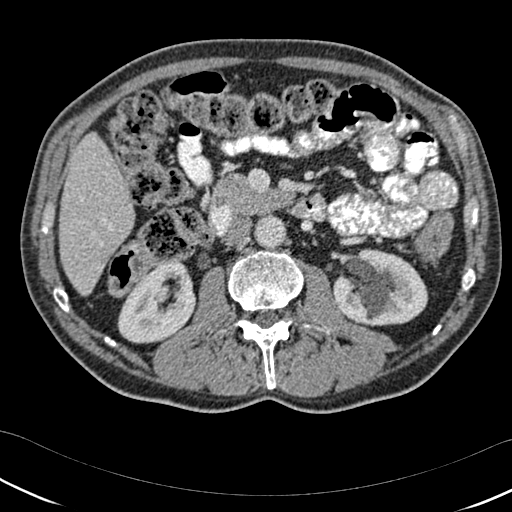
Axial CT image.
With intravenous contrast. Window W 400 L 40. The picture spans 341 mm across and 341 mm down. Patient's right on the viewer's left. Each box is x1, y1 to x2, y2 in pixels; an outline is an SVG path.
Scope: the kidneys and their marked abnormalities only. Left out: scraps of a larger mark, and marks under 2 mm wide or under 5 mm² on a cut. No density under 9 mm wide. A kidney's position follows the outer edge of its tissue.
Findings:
The right renal parenchyma is at x1=117 y1=258 x2=196 y2=344. Left kidney x1=332 y1=249 x2=430 y2=325, cut through its mid portion.
The right kidney shows no marked focal abnormality here.